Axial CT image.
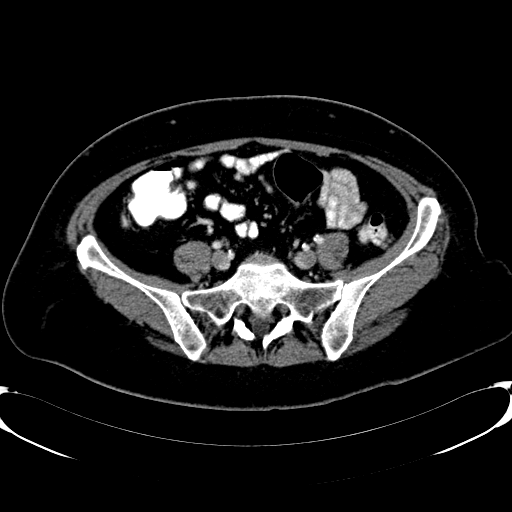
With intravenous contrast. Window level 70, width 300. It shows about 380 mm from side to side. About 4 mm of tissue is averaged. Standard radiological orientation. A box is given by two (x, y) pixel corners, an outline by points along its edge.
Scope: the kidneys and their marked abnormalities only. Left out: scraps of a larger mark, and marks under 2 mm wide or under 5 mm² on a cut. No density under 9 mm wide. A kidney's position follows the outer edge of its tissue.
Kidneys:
No kidney is on this slice, which lies about 5 cm below the level of the kidney.